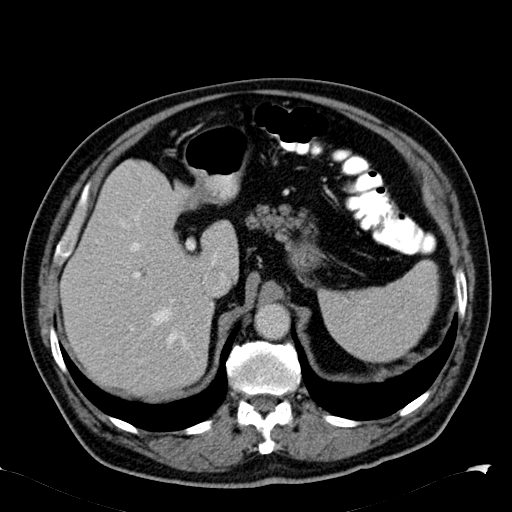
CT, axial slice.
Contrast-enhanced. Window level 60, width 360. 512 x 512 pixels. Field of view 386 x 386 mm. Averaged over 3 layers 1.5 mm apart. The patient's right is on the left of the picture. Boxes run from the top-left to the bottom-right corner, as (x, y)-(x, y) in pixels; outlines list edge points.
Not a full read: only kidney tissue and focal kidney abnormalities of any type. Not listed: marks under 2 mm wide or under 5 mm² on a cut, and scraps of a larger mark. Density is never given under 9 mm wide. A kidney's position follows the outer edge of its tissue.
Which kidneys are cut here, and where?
The slice lies above the level of the kidney, by about 3 cm; no kidney tissue is cut.
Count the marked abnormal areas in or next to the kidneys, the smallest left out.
None.